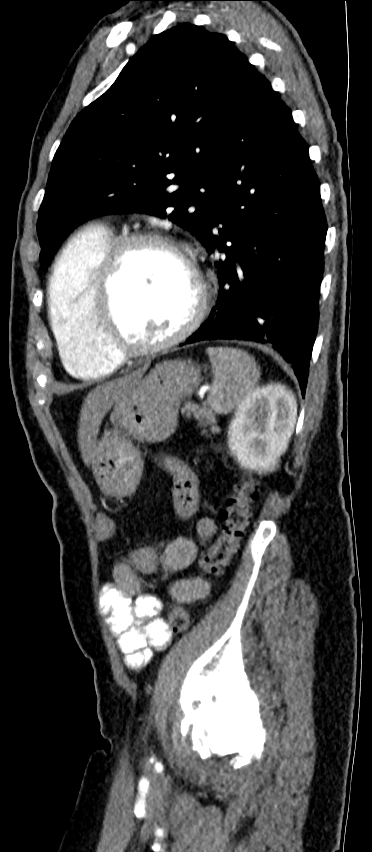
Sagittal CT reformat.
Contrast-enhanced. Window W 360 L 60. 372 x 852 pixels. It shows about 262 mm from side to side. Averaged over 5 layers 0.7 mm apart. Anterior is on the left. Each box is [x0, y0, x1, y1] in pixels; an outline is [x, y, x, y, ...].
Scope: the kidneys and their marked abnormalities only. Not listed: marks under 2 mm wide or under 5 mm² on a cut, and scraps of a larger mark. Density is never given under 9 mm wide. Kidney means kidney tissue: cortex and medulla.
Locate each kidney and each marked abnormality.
Left kidney tissue: outline [268, 384, 281, 385, 295, 397, 297, 405, 297, 417, 294, 431, 286, 445, 286, 448, 280, 461, 272, 469, 257, 471, 242, 466, 235, 457, 230, 446, 229, 430, 232, 419, 242, 400, 255, 389].
No abnormality is recorded in the left kidney on this cut.